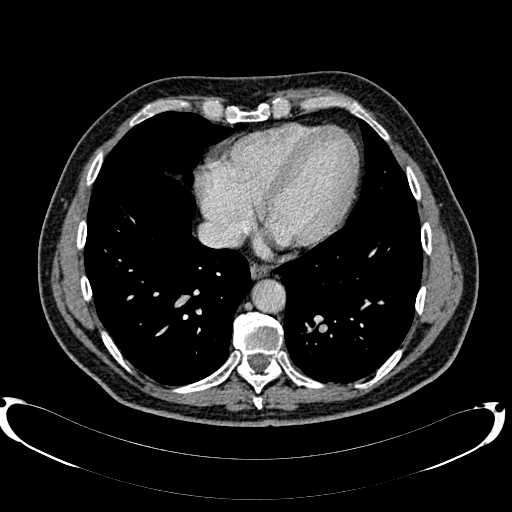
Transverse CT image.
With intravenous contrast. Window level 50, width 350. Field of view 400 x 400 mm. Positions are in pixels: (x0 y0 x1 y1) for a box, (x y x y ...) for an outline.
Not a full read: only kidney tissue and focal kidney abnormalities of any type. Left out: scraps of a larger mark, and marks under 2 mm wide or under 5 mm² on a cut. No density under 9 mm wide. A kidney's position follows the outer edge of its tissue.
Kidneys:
No kidney is on this slice, which lies about 6 cm above the level of the kidneys.